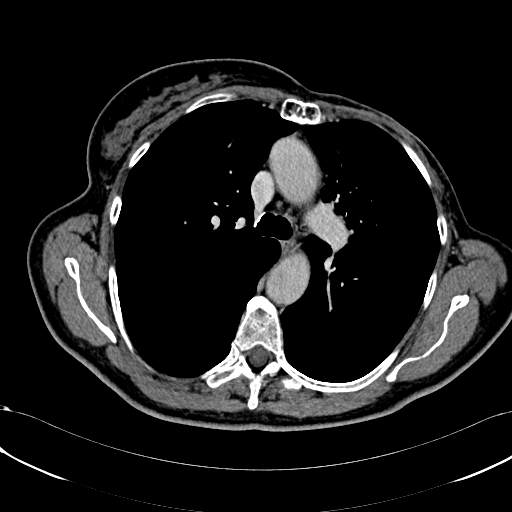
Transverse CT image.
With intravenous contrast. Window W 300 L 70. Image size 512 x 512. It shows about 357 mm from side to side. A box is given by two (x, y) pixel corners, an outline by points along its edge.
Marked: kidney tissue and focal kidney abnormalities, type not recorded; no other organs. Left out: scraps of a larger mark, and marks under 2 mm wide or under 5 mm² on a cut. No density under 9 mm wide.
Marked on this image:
The slice lies above the level of the kidneys, by about 20 cm; no kidney tissue is cut.